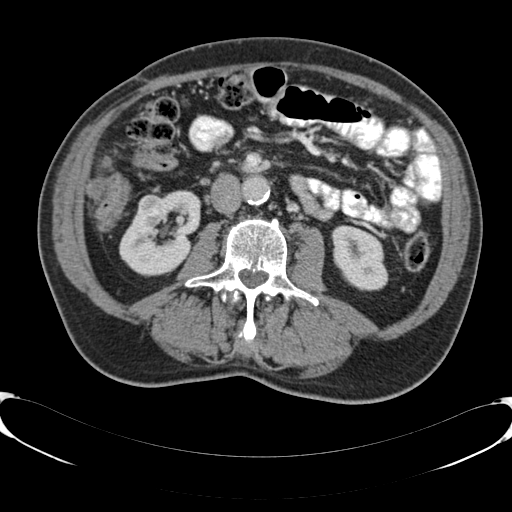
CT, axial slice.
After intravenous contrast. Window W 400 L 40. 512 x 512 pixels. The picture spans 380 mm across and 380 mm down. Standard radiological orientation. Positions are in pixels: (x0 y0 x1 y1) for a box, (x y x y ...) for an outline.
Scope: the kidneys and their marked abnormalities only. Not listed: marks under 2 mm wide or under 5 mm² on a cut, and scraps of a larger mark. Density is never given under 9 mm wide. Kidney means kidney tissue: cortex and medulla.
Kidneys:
Right kidney tissue: outline (184 190 195 193 201 202 201 223 200 220 199 228 197 225 194 231 188 234 186 237 191 246 188 256 173 269 164 273 158 275 147 275 140 273 132 268 125 259 121 258 120 242 126 230 135 221 139 213 139 204 141 200 146 196 149 197 143 203 143 206 145 209 150 210 156 204 156 199 154 198 155 196 161 198 164 195 172 193 174 191). Left kidney tissue: (331 224 390 292); the slice crosses its lower pole.
Focal lesion of the right kidney, anterior part, 11 mm, at (142 196 157 211).
The left kidney shows no marked focal lesion here.